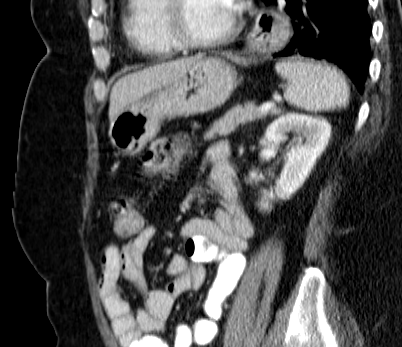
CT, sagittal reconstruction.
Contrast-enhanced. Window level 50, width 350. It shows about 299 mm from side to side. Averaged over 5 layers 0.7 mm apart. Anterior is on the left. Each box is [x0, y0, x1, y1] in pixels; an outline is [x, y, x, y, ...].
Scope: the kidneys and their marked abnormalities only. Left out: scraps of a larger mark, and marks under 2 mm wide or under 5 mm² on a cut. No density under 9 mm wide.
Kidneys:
Left kidney [260, 111, 333, 210].
No focal abnormality is marked in the left kidney on this image.